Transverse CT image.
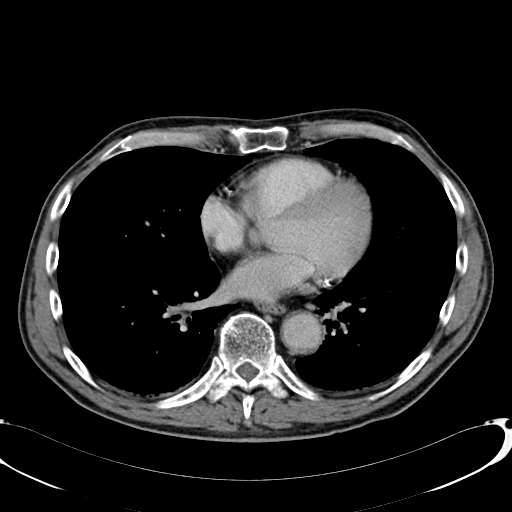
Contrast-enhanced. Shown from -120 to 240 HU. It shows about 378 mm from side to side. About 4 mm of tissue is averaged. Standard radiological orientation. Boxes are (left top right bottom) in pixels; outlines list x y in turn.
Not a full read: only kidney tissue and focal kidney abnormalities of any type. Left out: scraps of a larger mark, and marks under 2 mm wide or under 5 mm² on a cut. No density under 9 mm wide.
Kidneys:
The slice lies above the level of the kidneys, by about 11 cm; no kidney tissue is cut.